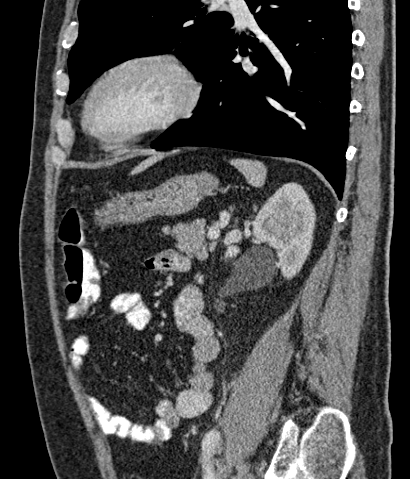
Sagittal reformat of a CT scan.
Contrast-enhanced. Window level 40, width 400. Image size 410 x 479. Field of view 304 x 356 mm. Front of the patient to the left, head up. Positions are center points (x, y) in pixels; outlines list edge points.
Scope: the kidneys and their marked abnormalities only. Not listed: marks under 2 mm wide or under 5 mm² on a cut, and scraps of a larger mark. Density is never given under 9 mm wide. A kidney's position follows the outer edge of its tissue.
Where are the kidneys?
Left kidney tissue: outline (288, 183) (297, 183) (303, 188) (311, 202) (313, 212) (315, 214) (315, 226) (313, 228) (311, 248) (300, 270) (293, 277) (284, 276) (278, 264) (278, 255) (276, 250) (264, 242) (261, 242) (256, 237) (253, 230) (254, 218) (260, 212) (260, 210) (266, 202) (269, 200) (269, 198) (279, 188).
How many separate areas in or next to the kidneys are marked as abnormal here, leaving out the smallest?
None.
The left kidney shows no marked lesion here.